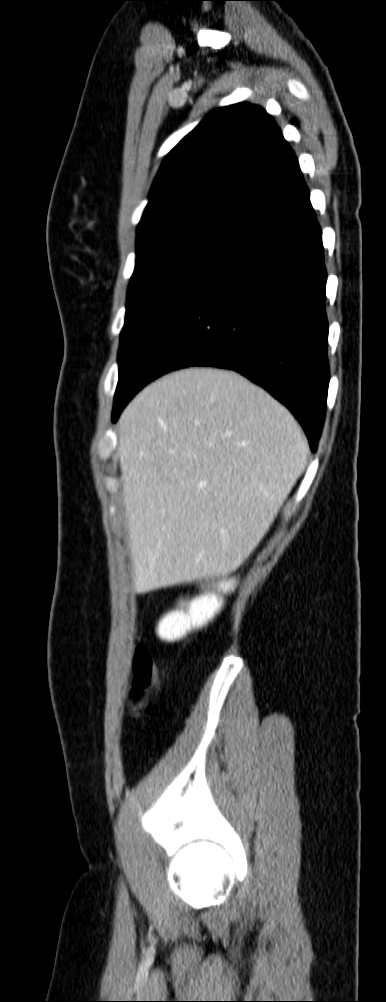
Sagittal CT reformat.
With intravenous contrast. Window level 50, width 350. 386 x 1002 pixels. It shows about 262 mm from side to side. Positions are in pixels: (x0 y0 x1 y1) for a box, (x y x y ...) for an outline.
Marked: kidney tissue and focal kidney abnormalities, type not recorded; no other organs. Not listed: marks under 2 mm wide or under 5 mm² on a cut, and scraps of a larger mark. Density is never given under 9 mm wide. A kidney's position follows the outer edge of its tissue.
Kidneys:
Right kidney tissue: outline (224 580 234 581 235 587 223 597 222 606 219 612 210 622 199 629 191 629 188 633 178 639 164 639 157 633 159 621 178 605 187 606 194 598 201 596 205 591 208 591 210 589 216 591 221 582).
No lesion is recorded in the right kidney on this cut.